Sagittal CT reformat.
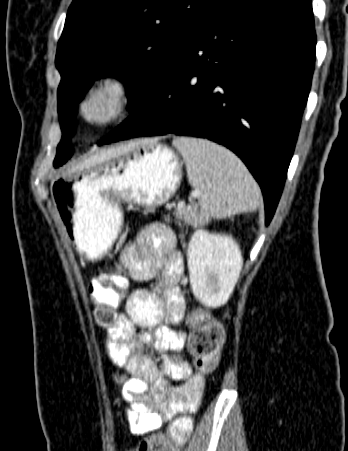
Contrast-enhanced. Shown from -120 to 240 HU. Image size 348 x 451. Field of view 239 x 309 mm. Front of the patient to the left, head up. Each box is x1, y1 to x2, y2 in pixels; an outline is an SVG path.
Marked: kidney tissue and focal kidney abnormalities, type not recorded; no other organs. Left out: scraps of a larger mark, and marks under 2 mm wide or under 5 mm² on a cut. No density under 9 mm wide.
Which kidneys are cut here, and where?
Left kidney x1=187 y1=228 x2=245 y2=311.
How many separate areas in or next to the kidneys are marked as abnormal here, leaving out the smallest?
None.
No focal abnormality is marked in the left kidney on this image.